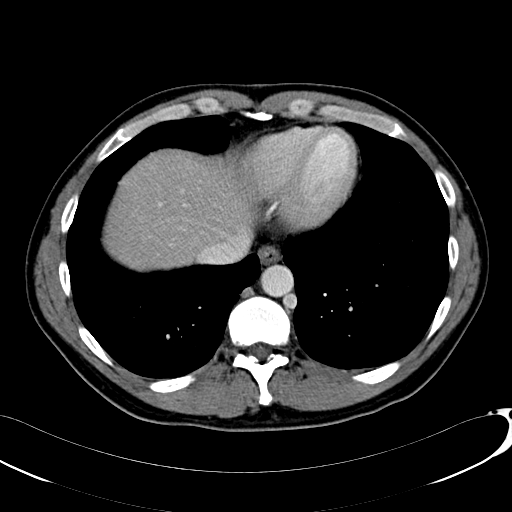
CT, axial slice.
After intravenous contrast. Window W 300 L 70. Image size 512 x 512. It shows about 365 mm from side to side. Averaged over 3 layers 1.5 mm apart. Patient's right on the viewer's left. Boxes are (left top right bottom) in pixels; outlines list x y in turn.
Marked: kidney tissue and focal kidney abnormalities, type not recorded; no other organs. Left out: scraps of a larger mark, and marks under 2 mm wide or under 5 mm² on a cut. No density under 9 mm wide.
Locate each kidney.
This slice is roughly 6 cm above the level of the kidneys and shows no kidney.
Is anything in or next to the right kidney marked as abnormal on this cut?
No.
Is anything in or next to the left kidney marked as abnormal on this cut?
No.